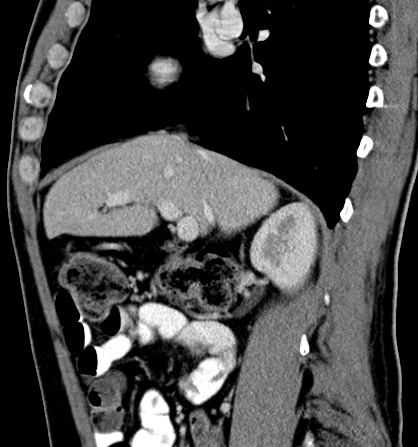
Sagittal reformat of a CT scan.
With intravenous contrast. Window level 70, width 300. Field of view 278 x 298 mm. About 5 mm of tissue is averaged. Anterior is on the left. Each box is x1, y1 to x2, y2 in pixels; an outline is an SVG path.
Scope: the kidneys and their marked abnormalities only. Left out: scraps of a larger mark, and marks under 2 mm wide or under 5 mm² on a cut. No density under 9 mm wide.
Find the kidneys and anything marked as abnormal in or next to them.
Right kidney tissue: outline M295 203H301L305 205L314 214L317 240L316 255L308 274L299 285L291 290H282L256 269L251 261L250 251L254 237L265 220L279 209L289 204Z.
No focal abnormality is marked in the right kidney on this image.